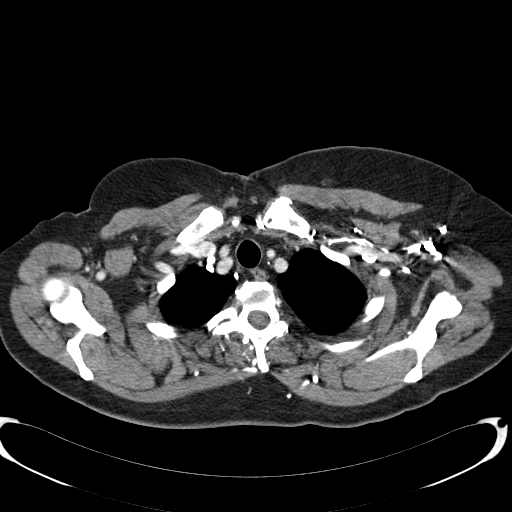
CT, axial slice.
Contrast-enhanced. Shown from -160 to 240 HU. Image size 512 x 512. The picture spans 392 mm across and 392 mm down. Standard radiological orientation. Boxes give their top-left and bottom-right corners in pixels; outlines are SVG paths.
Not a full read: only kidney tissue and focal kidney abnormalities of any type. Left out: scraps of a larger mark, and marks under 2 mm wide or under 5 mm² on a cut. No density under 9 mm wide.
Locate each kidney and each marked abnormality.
This slice is about 26 cm above the level of the kidneys and shows no kidney.